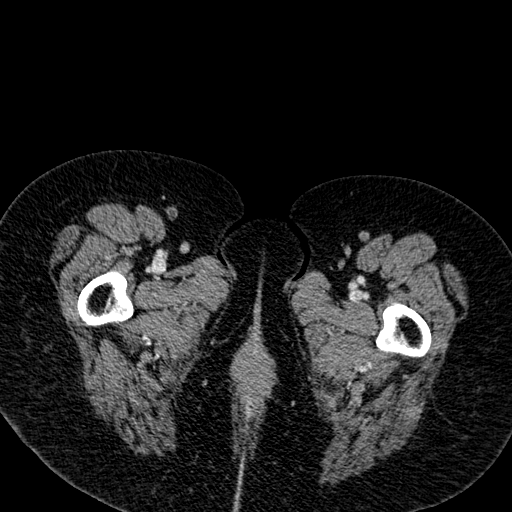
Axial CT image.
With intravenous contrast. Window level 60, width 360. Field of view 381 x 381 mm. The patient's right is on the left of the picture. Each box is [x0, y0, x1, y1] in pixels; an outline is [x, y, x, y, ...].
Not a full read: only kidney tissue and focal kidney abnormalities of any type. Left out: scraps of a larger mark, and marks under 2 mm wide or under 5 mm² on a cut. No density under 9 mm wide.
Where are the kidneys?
No kidney is on this slice, which lies roughly 21 cm below the level of the kidneys.
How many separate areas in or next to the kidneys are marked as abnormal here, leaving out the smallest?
None.